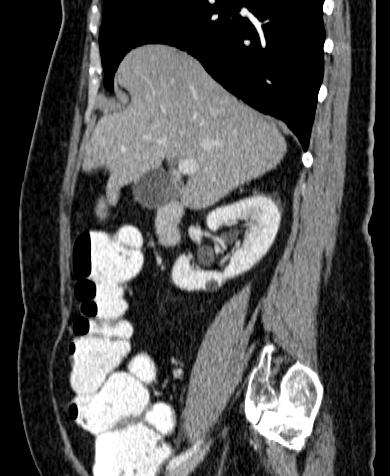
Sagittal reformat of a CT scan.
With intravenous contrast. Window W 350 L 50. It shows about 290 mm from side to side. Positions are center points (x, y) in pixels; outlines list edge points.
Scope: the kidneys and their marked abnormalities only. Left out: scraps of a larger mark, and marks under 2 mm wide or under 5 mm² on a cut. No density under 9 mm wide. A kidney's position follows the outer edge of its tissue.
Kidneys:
Right kidney tissue: outline (256, 191) (269, 196) (269, 198) (279, 208) (280, 212) (280, 222) (275, 239) (268, 252) (261, 260) (248, 272) (243, 272) (237, 276) (230, 276) (221, 285) (218, 285) (217, 282) (213, 279) (210, 280) (206, 284) (206, 291) (201, 288) (182, 288) (175, 284) (172, 271) (174, 269) (174, 264) (176, 260) (182, 254) (186, 254) (189, 257) (190, 263) (194, 268) (201, 268) (203, 270) (213, 270) (215, 272) (222, 272) (225, 269) (229, 264) (230, 259) (238, 246) (244, 242) (246, 232) (249, 227) (244, 220) (239, 220) (236, 224) (223, 224) (218, 228) (213, 229) (207, 223) (207, 216) (215, 208) (219, 208) (226, 204) (233, 204) (240, 200) (243, 200).
- 11 mm abnormality of the right kidney, at center (212, 285); mean about 0 HU, lower than the kidney tissue beside it (about 160 HU).